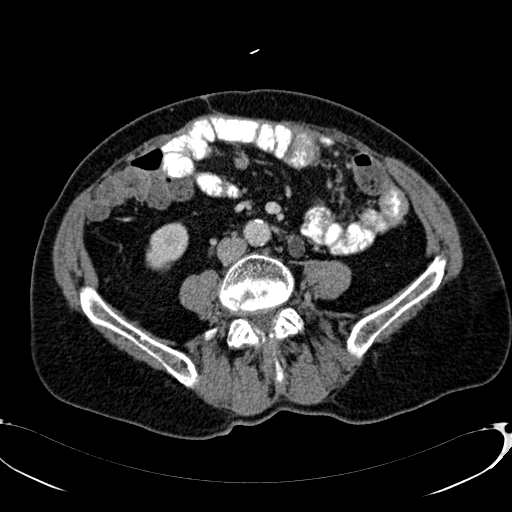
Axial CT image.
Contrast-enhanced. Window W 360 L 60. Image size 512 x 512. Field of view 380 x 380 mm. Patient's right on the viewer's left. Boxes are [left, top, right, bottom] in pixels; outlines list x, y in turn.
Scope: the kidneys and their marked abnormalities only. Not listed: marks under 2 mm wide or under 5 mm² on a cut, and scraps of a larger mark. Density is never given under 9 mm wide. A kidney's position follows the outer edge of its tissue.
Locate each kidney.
The right renal parenchyma is at [144, 221, 191, 270]. The left kidney is not seen on this cut.
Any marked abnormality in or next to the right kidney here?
No. No focal abnormality is marked in the right kidney on this image.
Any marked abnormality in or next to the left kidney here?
No.